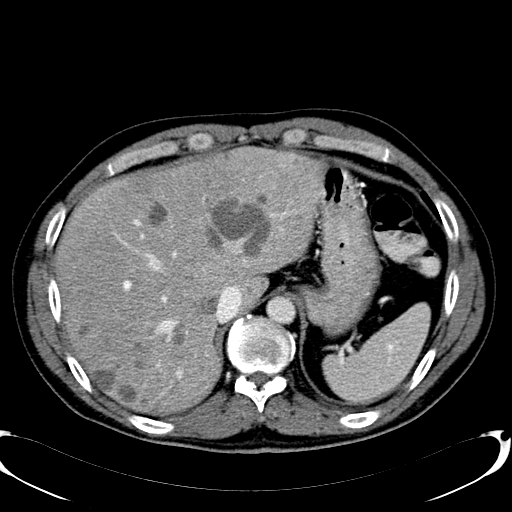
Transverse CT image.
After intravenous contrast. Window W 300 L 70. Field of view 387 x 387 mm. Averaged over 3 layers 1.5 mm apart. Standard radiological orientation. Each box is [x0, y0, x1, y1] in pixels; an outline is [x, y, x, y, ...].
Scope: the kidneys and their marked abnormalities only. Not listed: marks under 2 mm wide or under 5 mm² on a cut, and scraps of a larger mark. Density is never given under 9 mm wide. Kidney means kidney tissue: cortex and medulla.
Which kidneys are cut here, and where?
No kidney is on this slice, which lies less than 3 cm above the level of the kidney.
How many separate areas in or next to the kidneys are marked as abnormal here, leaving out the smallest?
None.